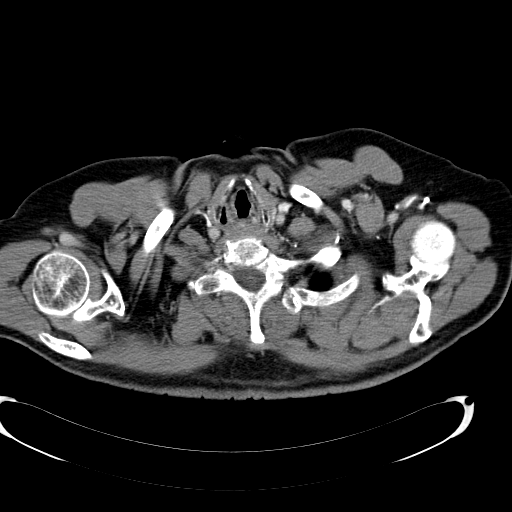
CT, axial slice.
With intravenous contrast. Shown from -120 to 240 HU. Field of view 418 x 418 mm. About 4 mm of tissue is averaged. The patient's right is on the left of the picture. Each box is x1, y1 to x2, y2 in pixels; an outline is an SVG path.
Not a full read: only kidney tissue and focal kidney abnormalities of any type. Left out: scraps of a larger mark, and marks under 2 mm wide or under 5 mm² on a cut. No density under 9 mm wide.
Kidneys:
No kidney is on this slice, which lies about 27 cm above the level of the kidneys.